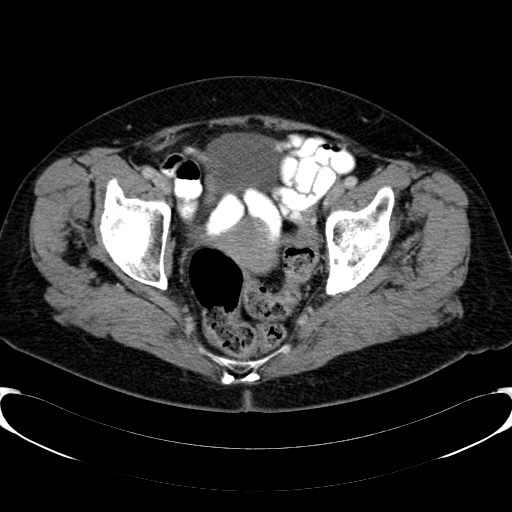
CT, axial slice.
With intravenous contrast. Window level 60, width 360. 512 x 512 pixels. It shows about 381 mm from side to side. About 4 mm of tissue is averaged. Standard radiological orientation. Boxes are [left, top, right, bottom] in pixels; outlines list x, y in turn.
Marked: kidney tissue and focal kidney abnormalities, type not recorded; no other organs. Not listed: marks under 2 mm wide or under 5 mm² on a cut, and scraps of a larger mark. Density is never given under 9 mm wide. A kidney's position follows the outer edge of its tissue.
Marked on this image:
This slice is about 11 cm below the level of the kidneys and shows no kidney.